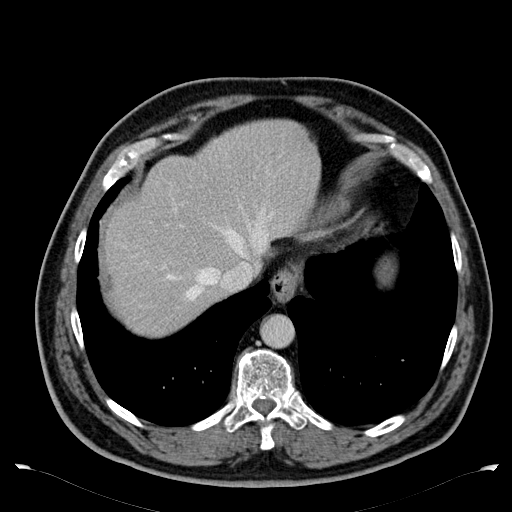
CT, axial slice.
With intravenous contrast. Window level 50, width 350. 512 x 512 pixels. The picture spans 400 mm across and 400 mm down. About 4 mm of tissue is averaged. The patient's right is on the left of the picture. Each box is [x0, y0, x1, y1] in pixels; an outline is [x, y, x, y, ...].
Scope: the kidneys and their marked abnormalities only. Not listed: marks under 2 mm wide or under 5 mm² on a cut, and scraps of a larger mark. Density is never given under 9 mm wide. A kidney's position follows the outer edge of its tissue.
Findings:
No kidney is on this slice, which lies roughly 4 cm above the level of the kidneys.